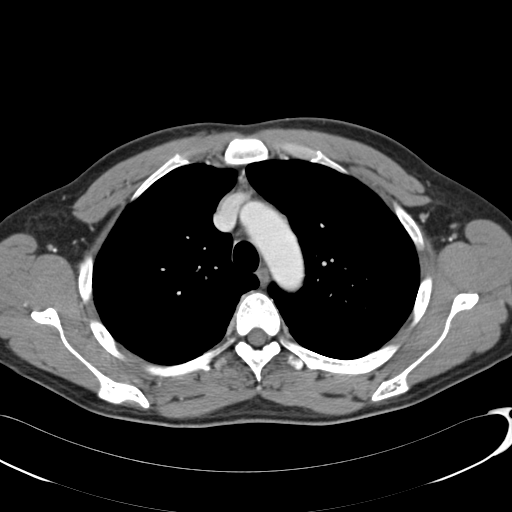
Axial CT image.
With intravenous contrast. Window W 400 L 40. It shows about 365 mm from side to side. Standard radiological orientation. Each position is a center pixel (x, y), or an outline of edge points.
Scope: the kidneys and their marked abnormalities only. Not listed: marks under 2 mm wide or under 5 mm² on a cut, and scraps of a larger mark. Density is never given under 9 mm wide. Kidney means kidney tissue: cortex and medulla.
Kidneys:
No kidney is on this slice, which lies about 21 cm above the level of the kidneys.